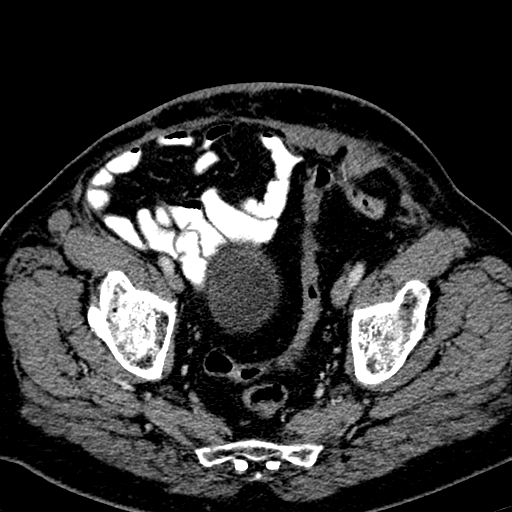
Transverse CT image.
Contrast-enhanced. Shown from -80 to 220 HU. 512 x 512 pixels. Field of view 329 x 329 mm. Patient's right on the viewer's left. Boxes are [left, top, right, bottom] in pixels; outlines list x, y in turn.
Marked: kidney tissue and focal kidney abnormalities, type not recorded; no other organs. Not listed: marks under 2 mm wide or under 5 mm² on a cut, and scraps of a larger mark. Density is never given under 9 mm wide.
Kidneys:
No kidney is on this slice, which lies about 12 cm below the level of the kidneys.